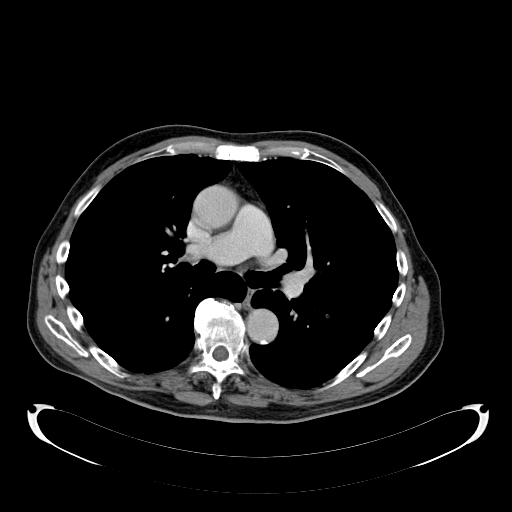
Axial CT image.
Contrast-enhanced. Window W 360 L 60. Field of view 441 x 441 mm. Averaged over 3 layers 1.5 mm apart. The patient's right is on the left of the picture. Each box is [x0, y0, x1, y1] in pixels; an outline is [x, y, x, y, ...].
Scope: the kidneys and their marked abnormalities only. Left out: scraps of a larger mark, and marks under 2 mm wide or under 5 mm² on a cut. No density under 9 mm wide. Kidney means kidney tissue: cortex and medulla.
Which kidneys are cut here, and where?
No kidney is on this slice, which lies about 14 cm above the level of the kidneys.
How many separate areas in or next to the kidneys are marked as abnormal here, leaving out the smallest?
None.